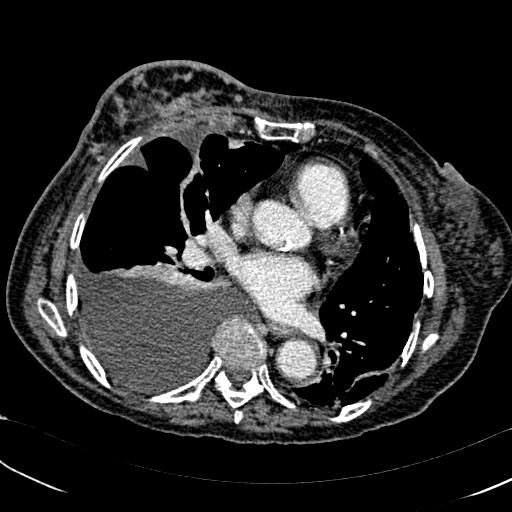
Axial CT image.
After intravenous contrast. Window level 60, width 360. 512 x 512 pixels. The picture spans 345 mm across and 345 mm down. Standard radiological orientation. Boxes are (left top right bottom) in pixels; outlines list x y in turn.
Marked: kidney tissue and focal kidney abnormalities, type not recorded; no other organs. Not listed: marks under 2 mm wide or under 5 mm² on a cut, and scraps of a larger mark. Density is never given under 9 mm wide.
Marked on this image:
No kidney is on this slice, which lies roughly 10 cm above the level of the kidney.